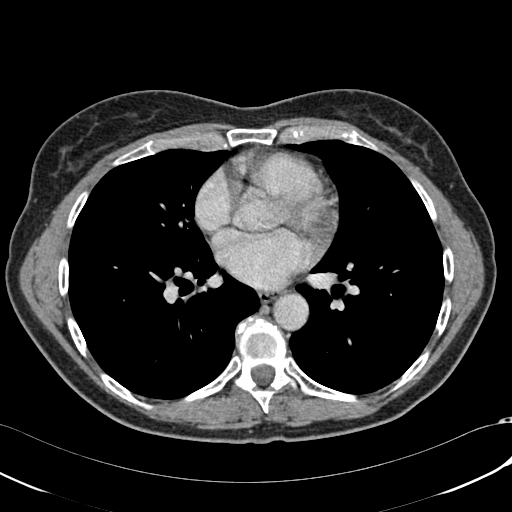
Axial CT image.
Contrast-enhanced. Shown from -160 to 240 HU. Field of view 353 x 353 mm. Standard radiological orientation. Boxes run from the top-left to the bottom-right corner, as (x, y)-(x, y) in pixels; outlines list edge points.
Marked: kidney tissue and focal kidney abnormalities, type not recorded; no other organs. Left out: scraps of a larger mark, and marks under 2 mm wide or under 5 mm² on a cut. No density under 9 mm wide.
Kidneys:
No kidney is on this slice, which lies roughly 11 cm above the level of the kidneys.